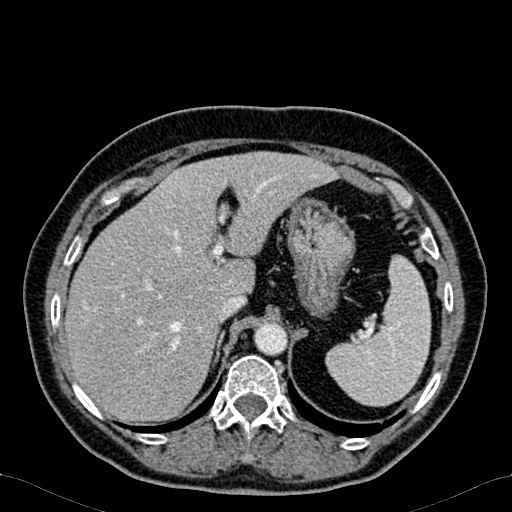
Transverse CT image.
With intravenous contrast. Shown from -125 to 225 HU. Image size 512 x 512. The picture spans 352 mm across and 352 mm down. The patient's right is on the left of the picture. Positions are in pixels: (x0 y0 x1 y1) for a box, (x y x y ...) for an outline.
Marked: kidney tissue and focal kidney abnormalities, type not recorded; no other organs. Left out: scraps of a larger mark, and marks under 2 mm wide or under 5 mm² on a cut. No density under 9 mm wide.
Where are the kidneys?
This slice is less than 3 cm above the level of the kidney and shows no kidney.
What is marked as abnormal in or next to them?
None.